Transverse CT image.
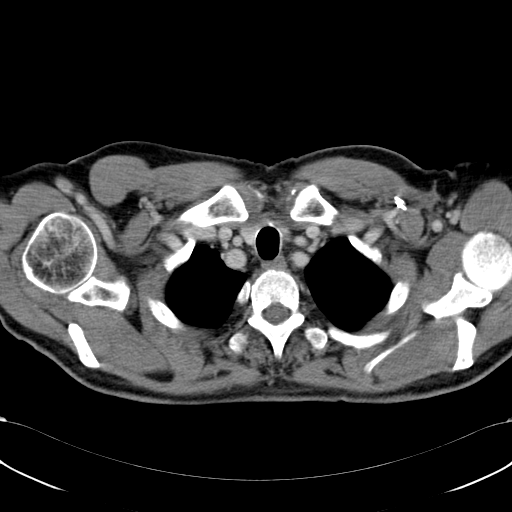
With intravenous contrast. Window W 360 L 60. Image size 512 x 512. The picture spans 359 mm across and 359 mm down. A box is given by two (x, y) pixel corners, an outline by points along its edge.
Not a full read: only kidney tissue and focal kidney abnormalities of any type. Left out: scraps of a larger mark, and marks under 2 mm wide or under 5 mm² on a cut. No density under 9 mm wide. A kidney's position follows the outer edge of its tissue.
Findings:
The slice lies above the level of the kidneys, by about 27 cm; no kidney tissue is cut.